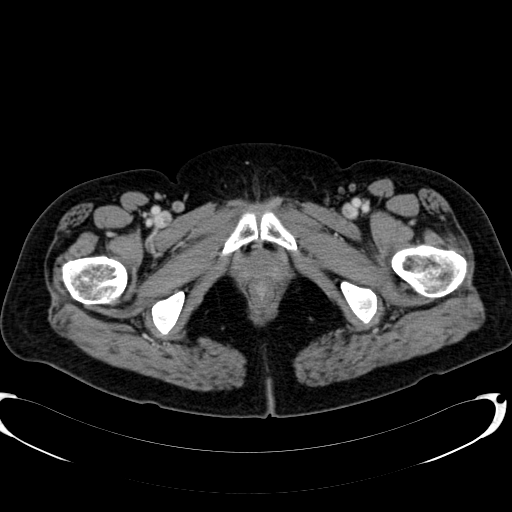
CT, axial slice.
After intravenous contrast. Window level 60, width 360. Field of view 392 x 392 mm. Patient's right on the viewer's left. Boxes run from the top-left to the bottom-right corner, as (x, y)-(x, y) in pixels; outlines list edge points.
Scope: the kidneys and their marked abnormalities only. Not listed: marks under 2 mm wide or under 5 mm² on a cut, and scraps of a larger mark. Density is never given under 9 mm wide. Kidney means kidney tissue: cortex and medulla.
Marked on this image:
No kidney is on this slice, which lies about 20 cm below the level of the kidneys.